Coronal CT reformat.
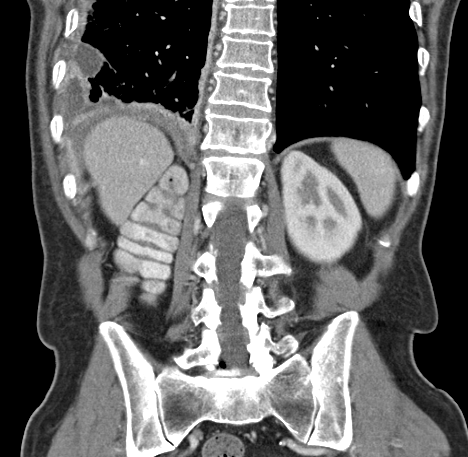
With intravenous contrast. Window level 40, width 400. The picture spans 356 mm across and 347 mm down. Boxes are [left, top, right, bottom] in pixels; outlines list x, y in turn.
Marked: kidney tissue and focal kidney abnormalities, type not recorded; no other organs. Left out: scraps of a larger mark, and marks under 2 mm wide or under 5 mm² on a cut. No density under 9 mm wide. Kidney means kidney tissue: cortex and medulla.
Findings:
No right kidney on this image. Left kidney tissue: outline [291, 150, 304, 152, 318, 164, 334, 174, 350, 193, 359, 211, 362, 227, 356, 237, 353, 246, 341, 258, 333, 263, 317, 262, 306, 256, 295, 246, 288, 233, 283, 204, 282, 167, 285, 157].